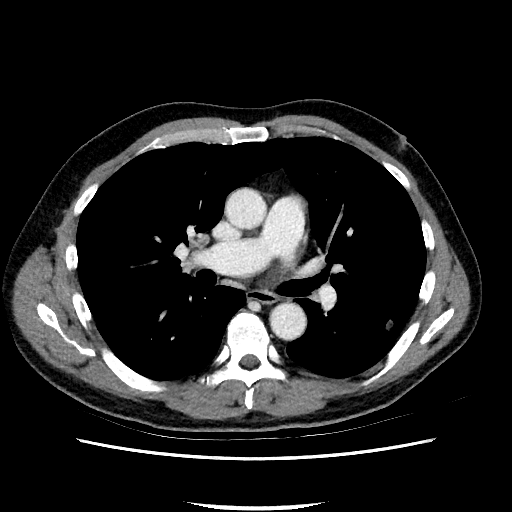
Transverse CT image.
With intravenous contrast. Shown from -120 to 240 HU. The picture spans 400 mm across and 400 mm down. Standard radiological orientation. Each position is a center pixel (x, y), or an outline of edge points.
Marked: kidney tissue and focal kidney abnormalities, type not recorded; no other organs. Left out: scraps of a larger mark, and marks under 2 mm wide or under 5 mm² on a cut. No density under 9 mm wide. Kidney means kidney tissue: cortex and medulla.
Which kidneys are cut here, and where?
This slice is about 14 cm above the level of the kidneys and shows no kidney.
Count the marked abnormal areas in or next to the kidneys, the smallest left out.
None.